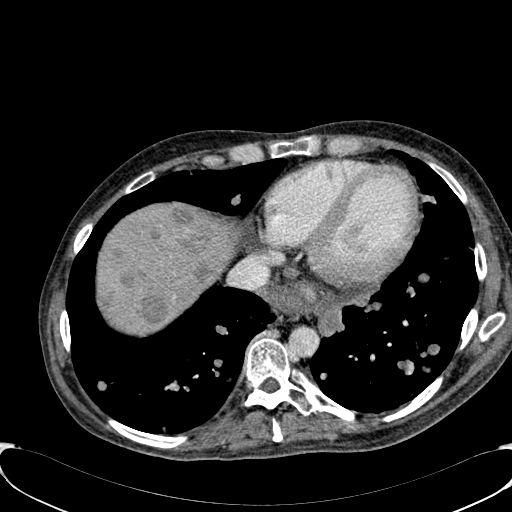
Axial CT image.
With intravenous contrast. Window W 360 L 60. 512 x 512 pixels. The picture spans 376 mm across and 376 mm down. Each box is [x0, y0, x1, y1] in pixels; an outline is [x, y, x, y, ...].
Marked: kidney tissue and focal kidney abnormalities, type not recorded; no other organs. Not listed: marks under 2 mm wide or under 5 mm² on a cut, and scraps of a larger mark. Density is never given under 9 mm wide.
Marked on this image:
The slice lies above the level of the kidneys, by roughly 8 cm; no kidney tissue is cut.